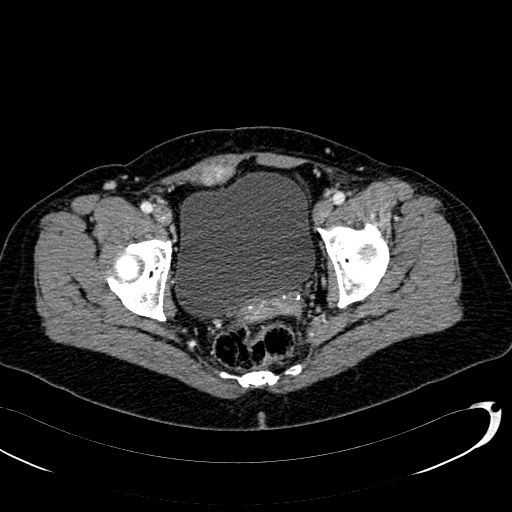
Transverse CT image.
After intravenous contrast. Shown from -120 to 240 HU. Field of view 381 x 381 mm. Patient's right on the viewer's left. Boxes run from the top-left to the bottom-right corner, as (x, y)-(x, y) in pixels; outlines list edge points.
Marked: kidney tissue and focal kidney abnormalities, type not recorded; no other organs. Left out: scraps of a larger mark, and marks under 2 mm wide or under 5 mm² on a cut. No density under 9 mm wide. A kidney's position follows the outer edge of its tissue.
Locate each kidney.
The slice lies below the level of the kidneys, by roughly 13 cm; no kidney tissue is cut.
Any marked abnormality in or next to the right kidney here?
No.
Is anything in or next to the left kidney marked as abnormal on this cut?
No.